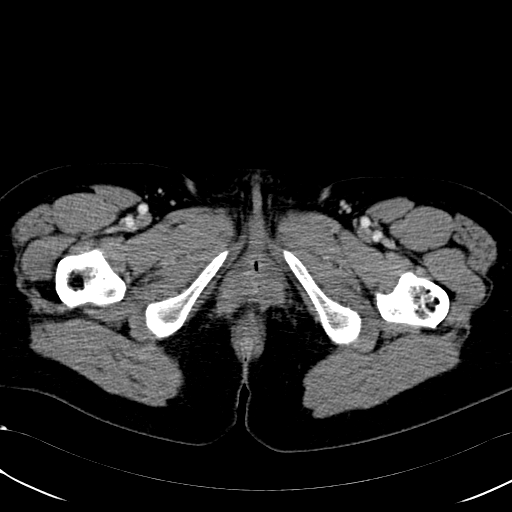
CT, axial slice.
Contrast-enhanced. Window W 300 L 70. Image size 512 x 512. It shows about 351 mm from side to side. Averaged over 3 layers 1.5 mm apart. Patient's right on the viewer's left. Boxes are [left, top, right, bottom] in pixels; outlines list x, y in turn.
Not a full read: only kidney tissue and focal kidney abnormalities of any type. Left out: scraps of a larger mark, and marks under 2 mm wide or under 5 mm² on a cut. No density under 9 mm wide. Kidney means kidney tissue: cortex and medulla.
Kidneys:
The slice lies below the level of the kidneys, by about 23 cm; no kidney tissue is cut.